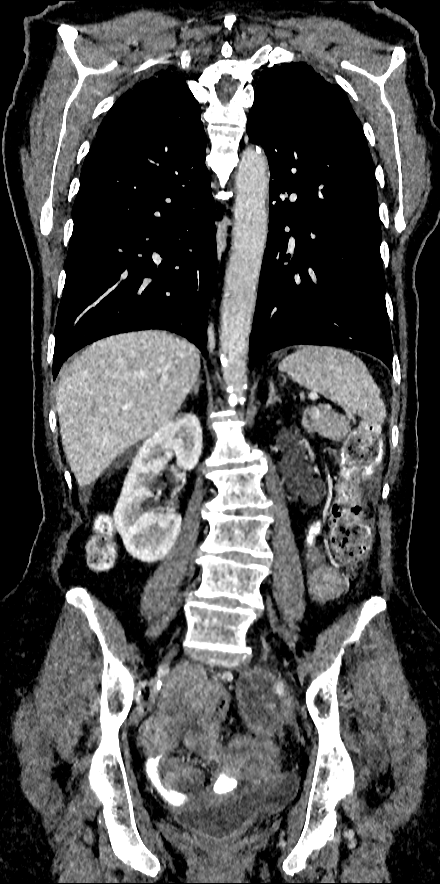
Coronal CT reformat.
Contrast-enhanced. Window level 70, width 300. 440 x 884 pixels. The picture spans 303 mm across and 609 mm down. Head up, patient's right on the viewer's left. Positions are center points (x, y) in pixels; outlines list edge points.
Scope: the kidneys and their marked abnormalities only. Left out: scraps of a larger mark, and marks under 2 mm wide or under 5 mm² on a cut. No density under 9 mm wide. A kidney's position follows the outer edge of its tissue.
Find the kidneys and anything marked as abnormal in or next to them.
Right kidney tissue: outline (187, 413) (196, 415) (201, 429) (201, 452) (197, 459) (197, 463) (193, 468) (184, 470) (179, 466) (174, 451) (170, 448) (167, 449) (163, 454) (149, 496) (144, 500) (145, 502) (143, 504) (145, 508) (154, 514) (178, 511) (181, 517) (179, 532) (167, 554) (155, 561) (143, 561) (133, 557) (130, 554) (122, 534) (115, 525) (114, 514) (117, 510) (118, 500) (121, 496) (123, 482) (130, 469) (132, 462) (136, 458) (145, 442) (151, 438) (163, 425) (171, 420) (174, 420) (180, 415). Left kidney tissue: in two parts, center (309, 451) and center (316, 471).
No focal lesion is recorded in either kidney on this cut.